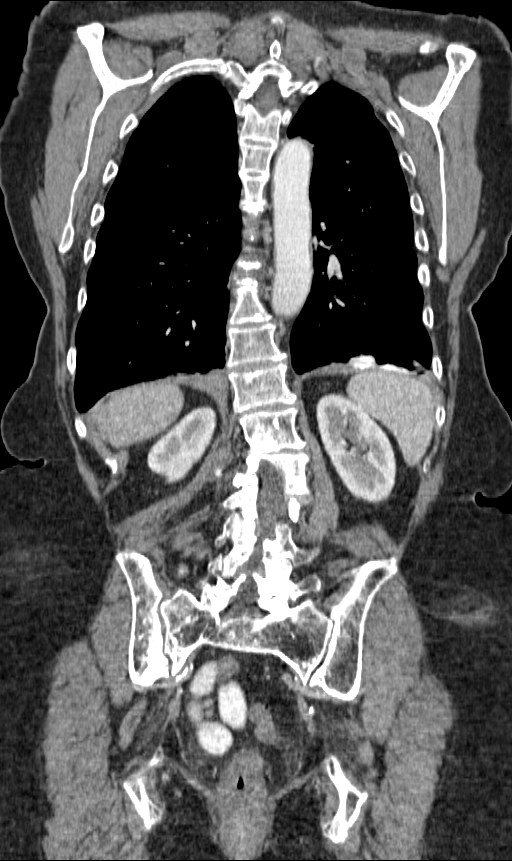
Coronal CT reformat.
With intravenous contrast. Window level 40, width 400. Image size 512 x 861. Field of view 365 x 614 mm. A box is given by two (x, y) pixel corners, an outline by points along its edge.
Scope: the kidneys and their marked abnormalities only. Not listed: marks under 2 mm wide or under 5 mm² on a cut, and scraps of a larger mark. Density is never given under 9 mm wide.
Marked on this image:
Right kidney tissue: outline (199, 406) (209, 406) (215, 413) (216, 419) (215, 431) (201, 458) (194, 463) (189, 469) (189, 471) (179, 480) (169, 480) (166, 476) (162, 476) (154, 471) (151, 471) (149, 465) (149, 454) (154, 444) (165, 433) (175, 427) (190, 412) (195, 410). Left kidney tissue: outline (333, 393) (343, 398) (346, 398) (351, 402) (355, 402) (357, 406) (360, 406) (363, 411) (369, 415) (383, 430) (383, 432) (386, 434) (386, 437) (390, 442) (391, 449) (394, 454) (394, 459) (396, 461) (396, 477) (394, 479) (394, 486) (389, 496) (383, 501) (364, 501) (352, 494) (346, 488) (339, 477) (338, 472) (331, 463) (330, 456) (327, 454) (325, 450) (320, 429) (318, 427) (317, 406) (321, 398).
The left kidney shows no marked abnormality here.